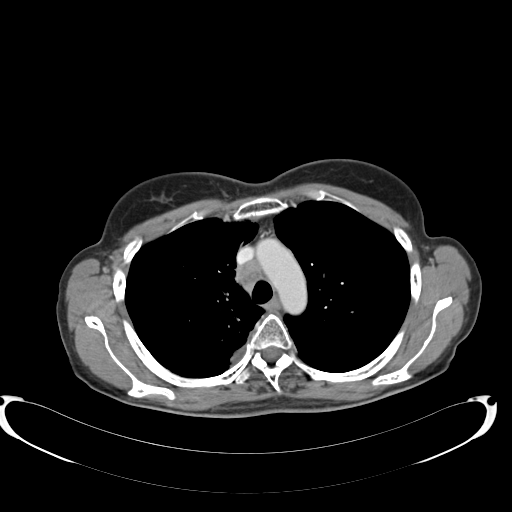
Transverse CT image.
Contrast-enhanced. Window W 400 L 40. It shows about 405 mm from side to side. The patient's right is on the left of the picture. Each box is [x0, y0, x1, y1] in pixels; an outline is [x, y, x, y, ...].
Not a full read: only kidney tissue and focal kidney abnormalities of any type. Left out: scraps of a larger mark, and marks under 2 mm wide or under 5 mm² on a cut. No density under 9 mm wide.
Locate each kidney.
No kidney is on this slice, which lies roughly 20 cm above the level of the kidney.
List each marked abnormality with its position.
None.